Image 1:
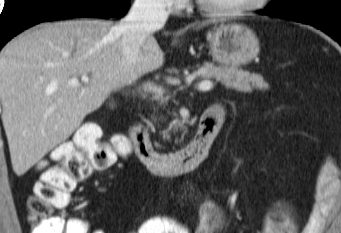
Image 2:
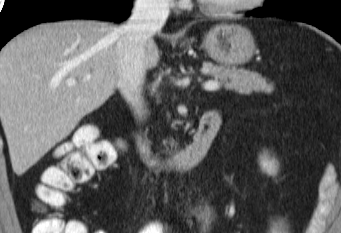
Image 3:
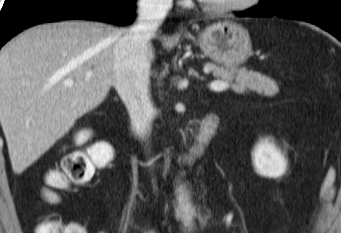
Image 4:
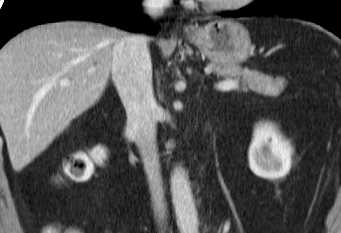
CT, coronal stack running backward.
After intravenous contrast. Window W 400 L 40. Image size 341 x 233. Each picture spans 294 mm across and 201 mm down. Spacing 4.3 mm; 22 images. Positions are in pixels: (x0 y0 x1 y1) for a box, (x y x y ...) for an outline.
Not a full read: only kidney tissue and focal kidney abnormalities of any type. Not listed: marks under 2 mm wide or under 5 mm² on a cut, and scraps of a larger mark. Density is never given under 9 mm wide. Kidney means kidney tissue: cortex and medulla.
Left kidney: first seen on image 2. Image 2: left kidney (258 153 278 177). The left kidney shows a lesion that goes on past image 4.
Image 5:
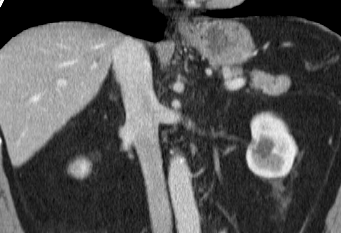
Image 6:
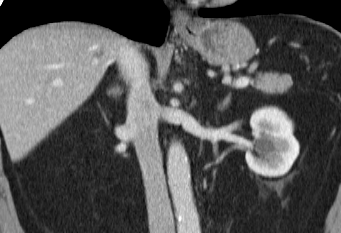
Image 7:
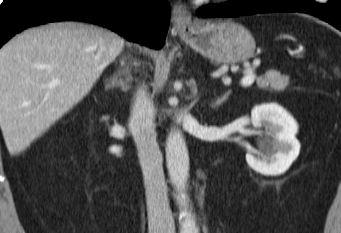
On image 5, left kidney (244 111 299 182). Lesion of the left kidney, anterior lower third, 16 mm, seen from image 3 to 7; on image 6 it is at (257 137 276 154); attenuation near 15 HU, near water density, darker than the nearby kidney tissue (about 75 HU).
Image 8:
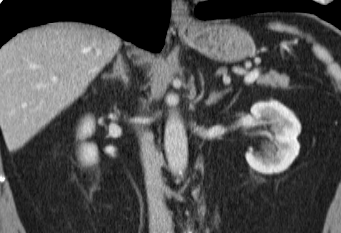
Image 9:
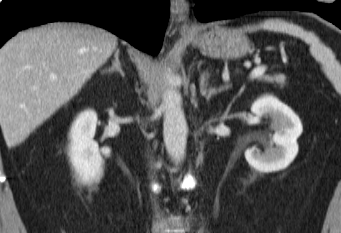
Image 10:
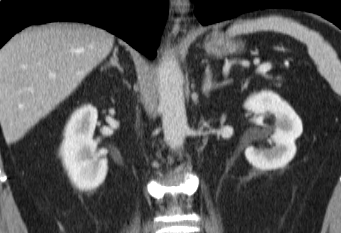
Right kidney: first seen on image 8. On image 8, left kidney (244 98 303 176).
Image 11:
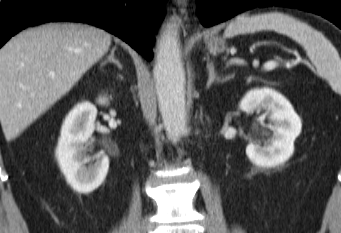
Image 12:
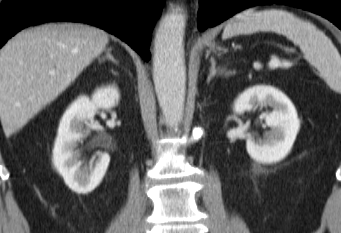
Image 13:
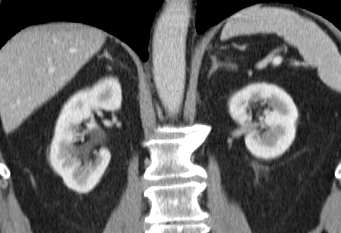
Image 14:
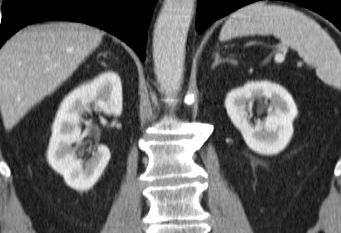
On image 12, right kidney (50 83 120 197) and left kidney (231 83 302 166). Images 11 to 14: no lesion recorded.
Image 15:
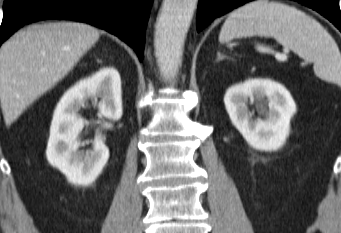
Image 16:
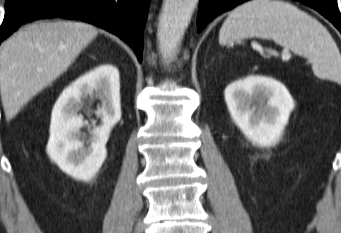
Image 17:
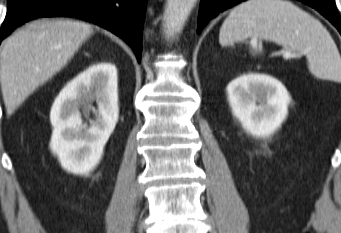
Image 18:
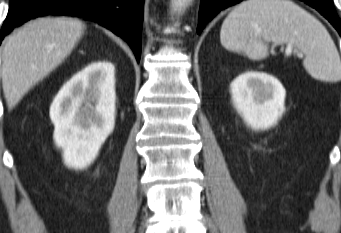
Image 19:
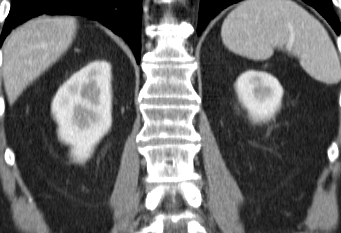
On image 18, right kidney (48 58 118 172) and left kidney (229 68 287 131). No lesion is marked on images 15 to 19.
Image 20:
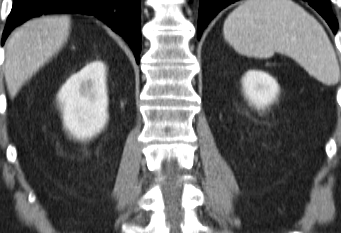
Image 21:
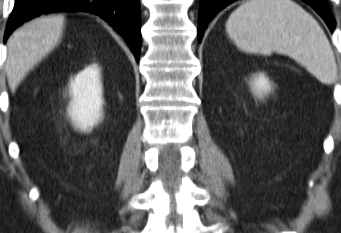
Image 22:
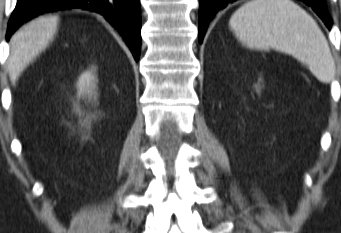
Image 21: right kidney (66 64 104 133) and left kidney (251 73 272 96). Images 20 to 22: no lesion recorded. The left kidney ends on image 21. Right kidney: last seen on image 22.
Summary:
Right kidney: about 12 cm long, about 160 mL of kidney tissue, no marked lesions.
Left kidney: about 12 cm long, about 150 mL of kidney tissue, one marked lesion.